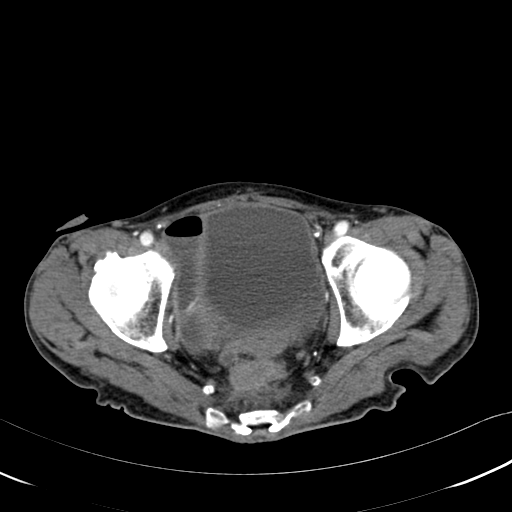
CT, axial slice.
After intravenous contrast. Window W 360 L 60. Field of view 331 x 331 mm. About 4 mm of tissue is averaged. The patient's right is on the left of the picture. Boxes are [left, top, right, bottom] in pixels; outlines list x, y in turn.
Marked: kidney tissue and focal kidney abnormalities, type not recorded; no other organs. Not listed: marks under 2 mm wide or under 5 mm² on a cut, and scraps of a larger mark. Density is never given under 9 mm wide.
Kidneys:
No kidney is on this slice, which lies roughly 17 cm below the level of the kidneys.